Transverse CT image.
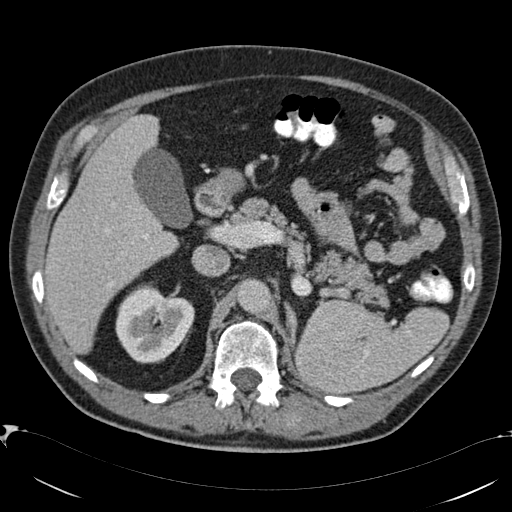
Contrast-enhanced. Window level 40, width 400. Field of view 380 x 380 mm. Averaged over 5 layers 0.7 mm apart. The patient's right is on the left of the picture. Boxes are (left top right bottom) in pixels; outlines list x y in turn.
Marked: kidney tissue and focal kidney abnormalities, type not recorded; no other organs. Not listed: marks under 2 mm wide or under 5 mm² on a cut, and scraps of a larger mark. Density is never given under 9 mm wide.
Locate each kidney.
Right kidney tissue: outline (143 288 151 288 152 290 158 291 164 298 178 298 187 300 193 306 194 309 194 321 191 324 190 331 186 335 185 340 177 347 177 349 174 352 169 354 163 360 153 363 143 363 135 360 124 348 123 343 120 341 119 335 117 334 117 319 119 318 121 306 133 292 142 290); the slice crosses its upper third. There is no left kidney.
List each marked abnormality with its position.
No lesion is recorded in the right kidney on this cut.